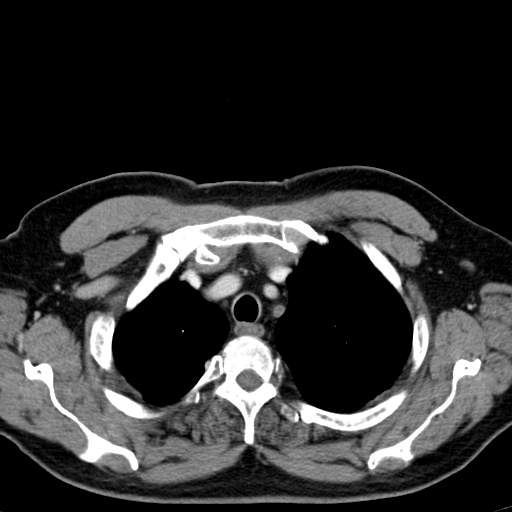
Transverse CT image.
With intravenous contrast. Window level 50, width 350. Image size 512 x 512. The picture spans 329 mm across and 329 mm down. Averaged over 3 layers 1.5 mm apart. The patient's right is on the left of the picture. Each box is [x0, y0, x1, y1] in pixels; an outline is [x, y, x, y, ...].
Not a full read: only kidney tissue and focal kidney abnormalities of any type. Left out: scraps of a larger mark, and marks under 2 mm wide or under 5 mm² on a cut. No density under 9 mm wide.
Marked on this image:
The slice lies above the level of the kidneys, by about 19 cm; no kidney tissue is cut.